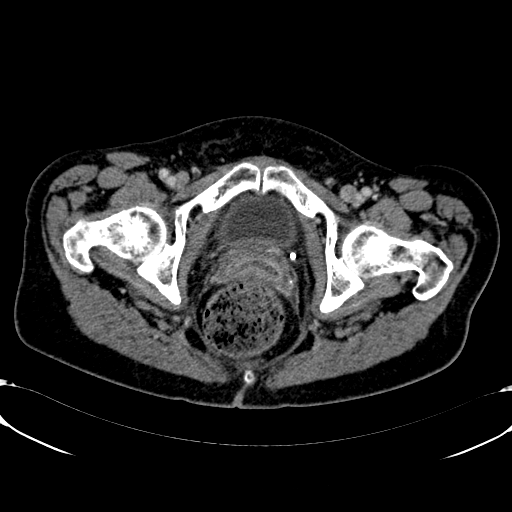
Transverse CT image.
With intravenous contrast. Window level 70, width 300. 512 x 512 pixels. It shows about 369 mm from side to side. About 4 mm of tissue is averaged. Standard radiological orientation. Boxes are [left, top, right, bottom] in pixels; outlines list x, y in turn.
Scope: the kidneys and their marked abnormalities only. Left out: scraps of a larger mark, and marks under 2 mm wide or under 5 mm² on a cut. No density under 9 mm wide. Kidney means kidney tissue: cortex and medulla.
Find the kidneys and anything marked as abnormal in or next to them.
This slice is roughly 17 cm below the level of the kidneys and shows no kidney.